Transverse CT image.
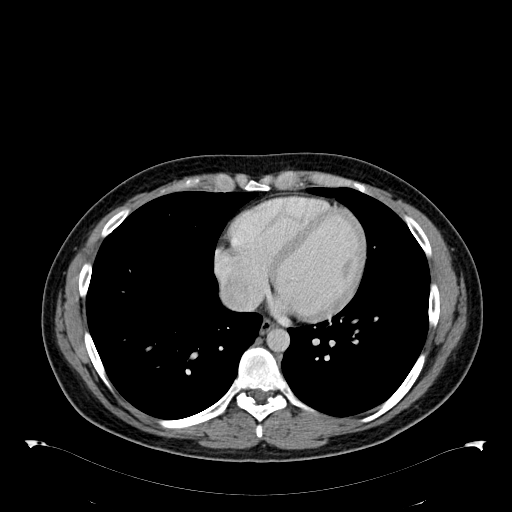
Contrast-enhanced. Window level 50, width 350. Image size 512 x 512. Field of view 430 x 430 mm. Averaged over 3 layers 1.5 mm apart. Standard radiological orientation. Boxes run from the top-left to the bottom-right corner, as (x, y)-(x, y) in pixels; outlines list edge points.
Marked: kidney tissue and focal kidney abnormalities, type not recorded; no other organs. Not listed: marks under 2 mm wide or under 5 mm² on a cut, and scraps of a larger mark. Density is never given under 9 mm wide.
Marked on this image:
The slice lies above the level of the kidneys, by about 9 cm; no kidney tissue is cut.